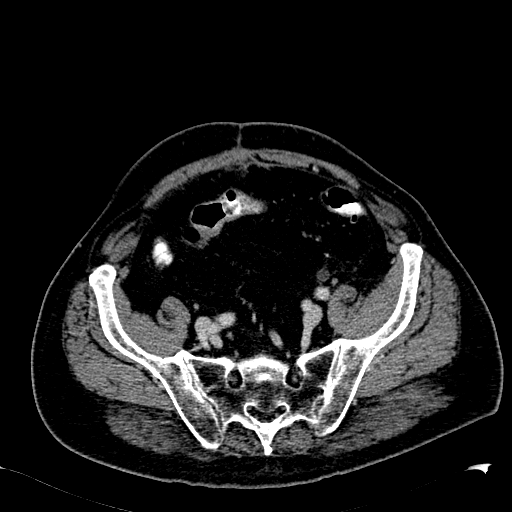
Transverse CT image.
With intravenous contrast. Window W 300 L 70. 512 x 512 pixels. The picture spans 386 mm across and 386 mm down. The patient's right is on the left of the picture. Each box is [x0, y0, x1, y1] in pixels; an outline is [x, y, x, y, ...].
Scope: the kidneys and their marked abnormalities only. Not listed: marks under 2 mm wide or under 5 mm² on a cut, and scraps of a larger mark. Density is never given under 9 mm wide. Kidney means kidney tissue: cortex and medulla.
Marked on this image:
This slice is about 6 cm below the level of the kidney and shows no kidney.